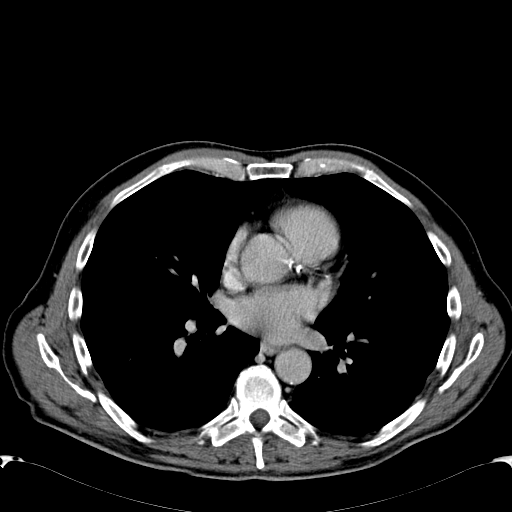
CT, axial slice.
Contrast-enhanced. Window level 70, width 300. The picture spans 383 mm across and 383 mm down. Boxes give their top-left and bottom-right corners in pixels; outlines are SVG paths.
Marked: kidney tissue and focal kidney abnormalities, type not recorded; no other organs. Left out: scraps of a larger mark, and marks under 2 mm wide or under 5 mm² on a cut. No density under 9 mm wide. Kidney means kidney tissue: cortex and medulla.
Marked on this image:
This slice is about 11 cm above the level of the kidneys and shows no kidney.